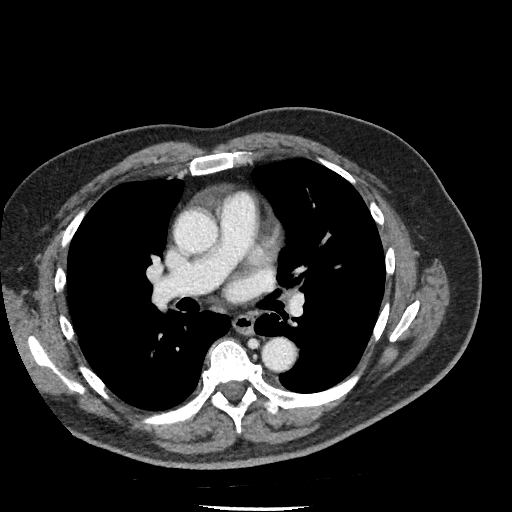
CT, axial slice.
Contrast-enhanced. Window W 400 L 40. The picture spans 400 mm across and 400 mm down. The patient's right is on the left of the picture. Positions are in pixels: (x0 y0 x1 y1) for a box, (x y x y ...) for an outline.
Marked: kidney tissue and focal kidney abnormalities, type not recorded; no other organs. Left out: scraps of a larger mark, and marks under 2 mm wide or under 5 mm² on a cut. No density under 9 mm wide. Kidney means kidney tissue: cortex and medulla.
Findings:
No kidney is on this slice, which lies about 12 cm above the level of the kidney.